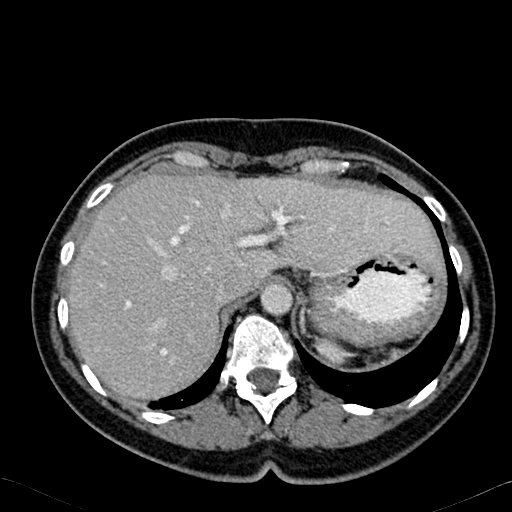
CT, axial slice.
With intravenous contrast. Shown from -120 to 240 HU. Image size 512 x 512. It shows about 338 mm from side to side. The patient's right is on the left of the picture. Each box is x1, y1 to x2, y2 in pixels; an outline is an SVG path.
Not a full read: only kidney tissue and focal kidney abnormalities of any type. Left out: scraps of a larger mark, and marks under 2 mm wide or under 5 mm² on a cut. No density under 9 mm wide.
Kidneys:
No right kidney on this image. Left kidney tissue: outline M321 339H327L344 348L347 353V363L346 364L335 363L318 353L316 350V344Z, at the level of its upper pole.
The left kidney shows no marked abnormality here.